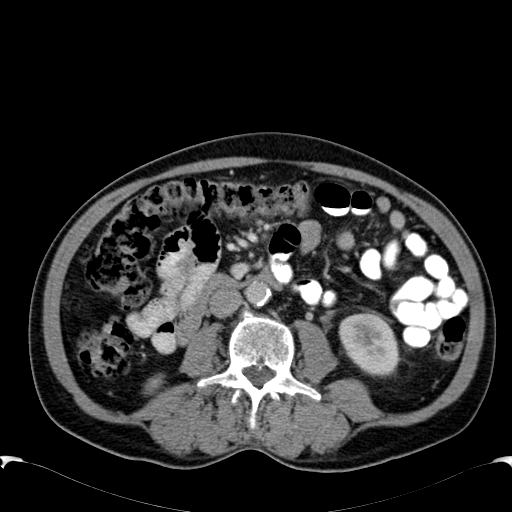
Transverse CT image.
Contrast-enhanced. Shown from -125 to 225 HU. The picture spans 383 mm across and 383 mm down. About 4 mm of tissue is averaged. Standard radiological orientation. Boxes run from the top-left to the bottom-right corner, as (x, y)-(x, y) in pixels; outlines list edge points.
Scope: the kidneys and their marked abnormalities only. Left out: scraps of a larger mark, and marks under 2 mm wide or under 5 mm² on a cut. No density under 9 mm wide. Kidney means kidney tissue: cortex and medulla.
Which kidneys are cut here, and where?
Right kidney (142, 372)-(166, 395), at the level of its lower pole. Left kidney tissue: (337, 312)-(401, 376), at the level of its lower pole.
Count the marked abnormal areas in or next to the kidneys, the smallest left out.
None.
No focal abnormality is marked in either kidney on this image.